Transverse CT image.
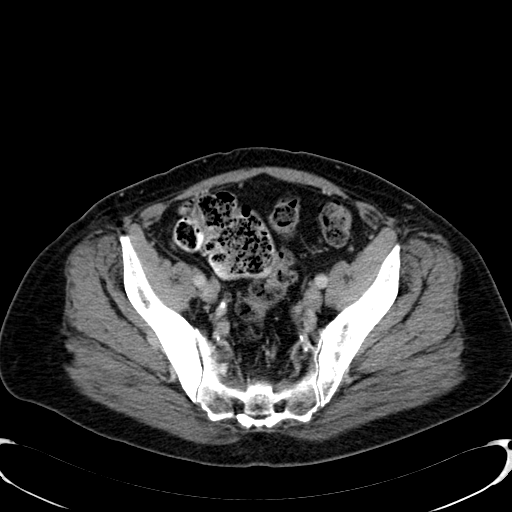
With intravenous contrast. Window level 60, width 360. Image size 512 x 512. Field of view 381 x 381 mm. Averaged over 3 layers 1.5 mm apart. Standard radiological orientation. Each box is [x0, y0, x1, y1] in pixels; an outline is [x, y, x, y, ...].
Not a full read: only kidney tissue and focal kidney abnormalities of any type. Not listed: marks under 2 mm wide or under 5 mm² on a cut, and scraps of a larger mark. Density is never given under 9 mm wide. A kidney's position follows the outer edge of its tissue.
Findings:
The slice lies below the level of the kidneys, by roughly 12 cm; no kidney tissue is cut.